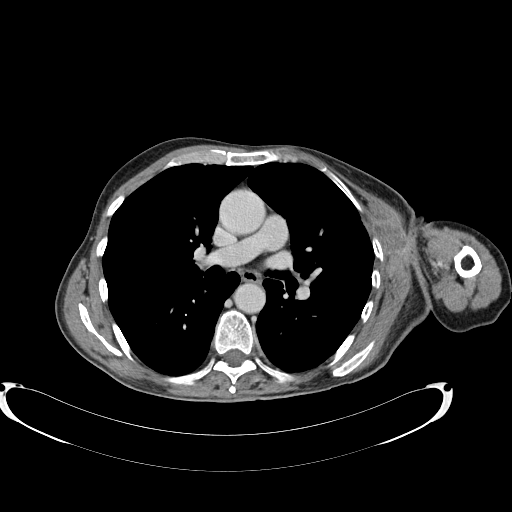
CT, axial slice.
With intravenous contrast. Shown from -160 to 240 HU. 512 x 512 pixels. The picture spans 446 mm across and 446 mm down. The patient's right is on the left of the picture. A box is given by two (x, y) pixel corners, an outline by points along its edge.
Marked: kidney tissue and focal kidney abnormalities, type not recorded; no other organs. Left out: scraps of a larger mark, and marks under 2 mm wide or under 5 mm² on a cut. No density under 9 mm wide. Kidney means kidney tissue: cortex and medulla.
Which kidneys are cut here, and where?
The slice lies above the level of the kidneys, by roughly 16 cm; no kidney tissue is cut.
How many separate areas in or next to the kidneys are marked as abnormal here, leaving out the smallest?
None.